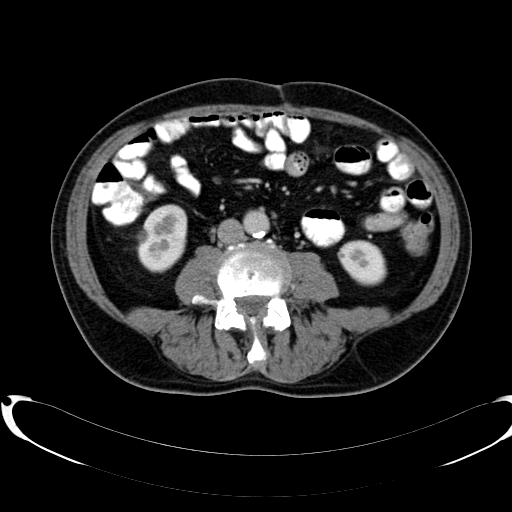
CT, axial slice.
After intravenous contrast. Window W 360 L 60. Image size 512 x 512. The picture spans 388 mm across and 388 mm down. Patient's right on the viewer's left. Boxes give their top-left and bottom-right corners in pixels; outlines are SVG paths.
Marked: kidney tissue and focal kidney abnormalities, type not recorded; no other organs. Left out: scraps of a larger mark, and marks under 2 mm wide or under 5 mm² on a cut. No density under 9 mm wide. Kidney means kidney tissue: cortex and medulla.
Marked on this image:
The right renal parenchyma is at x1=137 y1=203 x2=189 y2=274; the slice crosses its lower third. Left kidney tissue: x1=337 y1=238 x2=389 y2=287; the slice crosses its lower third.
[{"finding": "focal abnormality", "kidney": "right", "notes": "only its edge is cut here", "location": "x1=137 y1=229 x2=149 y2=243"},
{"finding": "focal abnormality", "kidney": "left", "notes": "smaller than 5 mm in this plane", "location": "x1=338 y1=252 x2=346 y2=259"}]